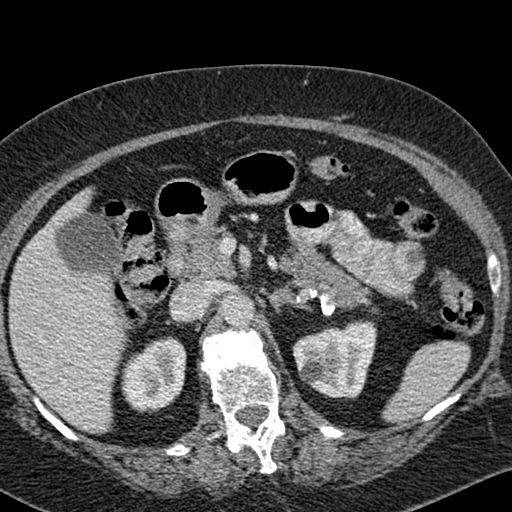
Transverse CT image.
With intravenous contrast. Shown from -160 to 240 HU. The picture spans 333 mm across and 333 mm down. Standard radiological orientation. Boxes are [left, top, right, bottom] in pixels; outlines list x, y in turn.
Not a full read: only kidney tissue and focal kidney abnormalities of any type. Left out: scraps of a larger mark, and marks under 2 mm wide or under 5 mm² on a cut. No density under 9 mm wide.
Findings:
Right kidney tissue: [119, 336, 188, 411], cut through its upper pole. Left kidney tissue: outline [357, 321, 372, 323, 372, 325, 375, 327, 375, 331, 377, 332, 377, 337, 375, 338, 374, 357, 372, 358, 371, 364, 367, 368, 366, 383, 364, 384, 363, 389, 357, 397, 329, 397, 328, 395, 323, 394, 322, 392, 317, 391, 314, 387, 312, 387, 312, 384, 322, 375, 323, 367, 318, 362, 314, 360, 309, 360, 304, 364, 301, 370, 298, 371, 297, 362, 295, 361, 294, 355, 295, 343, 301, 338, 308, 337, 309, 335, 316, 335, 320, 332, 343, 331, 349, 324, 356, 323]; the slice crosses its upper pole.
[{"finding": "lesion", "kidney": "left", "site": "medial part", "size": "17 by 14 mm", "density": "mean about 5 HU, darker than the nearby kidney tissue (about 95 HU)", "location": "[298, 359, 324, 385]"}]
The right kidney shows no marked lesion here.